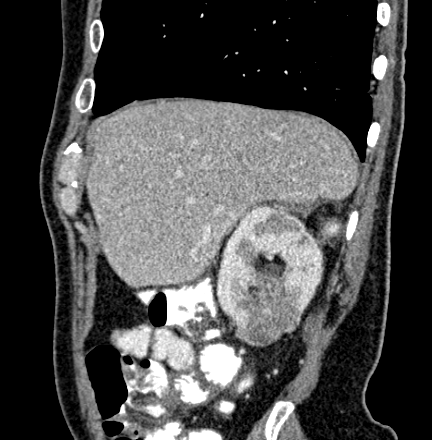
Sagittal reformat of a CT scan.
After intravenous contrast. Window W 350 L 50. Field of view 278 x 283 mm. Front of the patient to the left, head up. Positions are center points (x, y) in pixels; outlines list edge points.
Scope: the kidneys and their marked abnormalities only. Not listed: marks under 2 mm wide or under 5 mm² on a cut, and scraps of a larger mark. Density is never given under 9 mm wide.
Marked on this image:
Right kidney tissue: in two parts, outline (265, 207) (273, 207) (278, 210) (291, 211) (297, 214) (298, 219) (301, 223) (305, 225) (306, 231) (315, 240) (318, 248) (322, 252) (323, 277) (318, 287) (314, 291) (313, 296) (305, 306) (301, 318) (297, 320) (295, 317) (297, 311) (292, 307) (292, 302) (297, 299) (296, 296) (298, 294) (290, 293) (287, 291) (275, 291) (287, 278) (289, 273) (284, 259) (279, 253) (274, 250) (266, 251) (258, 258) (258, 275) (249, 283) (247, 287) (253, 290) (268, 291) (265, 297) (260, 300) (251, 297) (249, 298) (246, 302) (238, 303) (238, 307) (247, 309) (250, 315) (245, 326) (240, 326) (236, 328) (234, 320) (227, 314) (217, 296) (218, 273) (221, 266) (221, 260) (225, 248) (242, 218) (247, 213) and center (331, 230).
The right kidney has an abnormality of 48 x 35 mm, outline (269, 291) (288, 291) (291, 293) (298, 293) (296, 296) (298, 300) (292, 304) (292, 306) (297, 310) (295, 315) (298, 321) (298, 326) (291, 331) (285, 332) (275, 342) (273, 342) (270, 345) (249, 345) (243, 340) (240, 340) (236, 335) (238, 327) (244, 326) (250, 315) (249, 312) (246, 309) (238, 308) (237, 304) (238, 302) (246, 301) (250, 297) (261, 299); average density 65 HU, hypodense to the adjacent parenchyma (135 HU).